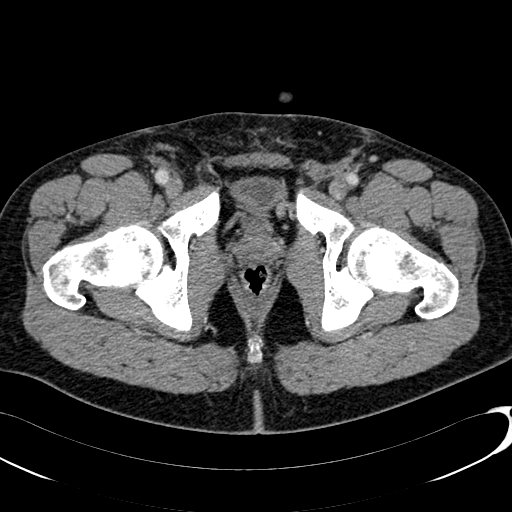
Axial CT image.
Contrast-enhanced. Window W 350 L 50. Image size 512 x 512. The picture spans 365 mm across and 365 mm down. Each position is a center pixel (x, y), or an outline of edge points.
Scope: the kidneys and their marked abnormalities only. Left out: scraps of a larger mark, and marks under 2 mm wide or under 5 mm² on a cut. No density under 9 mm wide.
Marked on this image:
The slice lies below the level of the kidneys, by about 21 cm; no kidney tissue is cut.